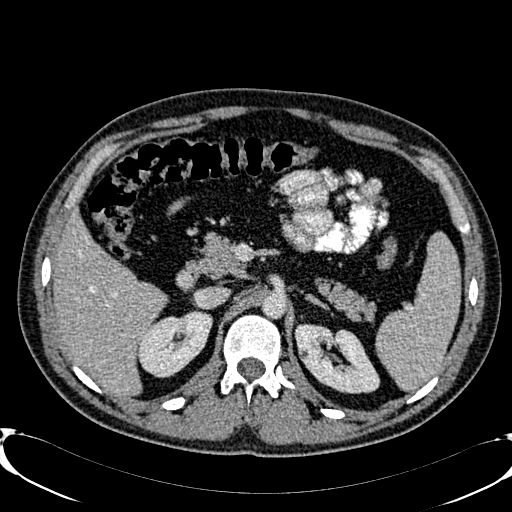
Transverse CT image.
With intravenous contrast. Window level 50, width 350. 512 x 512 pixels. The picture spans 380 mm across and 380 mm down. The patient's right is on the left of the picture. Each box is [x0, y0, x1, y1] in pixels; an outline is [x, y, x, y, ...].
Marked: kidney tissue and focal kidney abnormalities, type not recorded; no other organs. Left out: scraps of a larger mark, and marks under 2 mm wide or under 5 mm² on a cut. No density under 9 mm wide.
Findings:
Right kidney tissue: outline [192, 312, 202, 312, 207, 315, 210, 315, 209, 316, 212, 319, 212, 328, 210, 330, 209, 337, 207, 337, 205, 345, 197, 356, 194, 357, 178, 371, 178, 373, 175, 373, 165, 378, 154, 377, 155, 375, 148, 371, 142, 364, 141, 347, 143, 338, 146, 333, 161, 320, 168, 317, 183, 319]. Left kidney tissue: outline [301, 325, 314, 325, 324, 327, 330, 332, 332, 336, 335, 336, 340, 331, 350, 332, 363, 348, 366, 356, 378, 377, 378, 386, 371, 392, 349, 394, 332, 388, 319, 381, 310, 372, 303, 360, 307, 357, 308, 352, 306, 350, 304, 350, 299, 353, 298, 351, 295, 339, 295, 331, 297, 326, 299, 328].
7 x 6 mm abnormality of the left kidney, medial part, at [298, 349, 309, 360].
The right kidney shows no marked abnormality here.